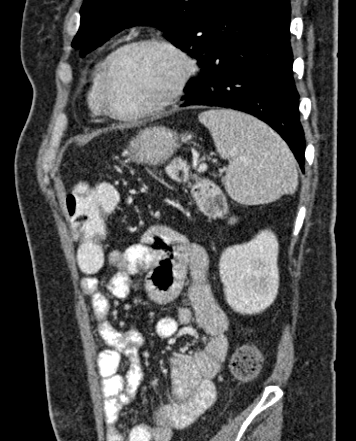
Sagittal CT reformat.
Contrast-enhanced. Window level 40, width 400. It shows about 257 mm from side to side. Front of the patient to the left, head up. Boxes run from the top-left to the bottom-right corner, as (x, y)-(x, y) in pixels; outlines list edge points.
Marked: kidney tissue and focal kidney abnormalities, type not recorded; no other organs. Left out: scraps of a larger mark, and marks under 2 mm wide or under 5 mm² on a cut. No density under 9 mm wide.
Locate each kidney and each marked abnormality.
The left renal parenchyma is at (218, 228)-(281, 316).
No abnormality is recorded in the left kidney on this cut.